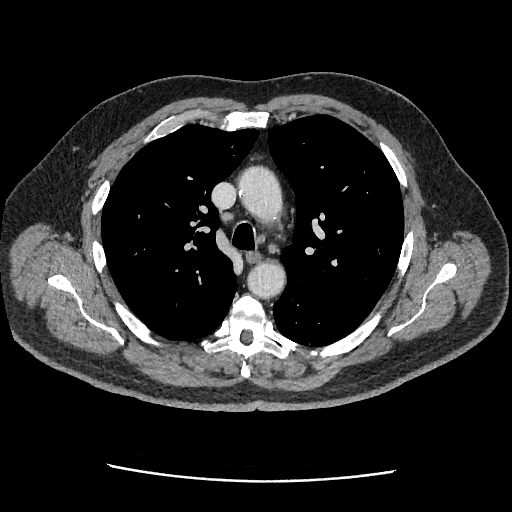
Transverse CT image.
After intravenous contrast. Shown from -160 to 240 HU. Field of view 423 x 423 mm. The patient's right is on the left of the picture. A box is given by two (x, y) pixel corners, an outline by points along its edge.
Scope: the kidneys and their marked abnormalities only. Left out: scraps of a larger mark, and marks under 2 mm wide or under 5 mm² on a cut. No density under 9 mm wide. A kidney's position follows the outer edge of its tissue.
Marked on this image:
The slice lies above the level of the kidneys, by about 18 cm; no kidney tissue is cut.